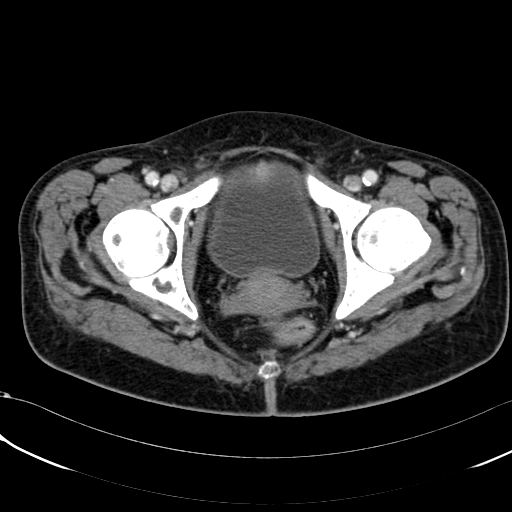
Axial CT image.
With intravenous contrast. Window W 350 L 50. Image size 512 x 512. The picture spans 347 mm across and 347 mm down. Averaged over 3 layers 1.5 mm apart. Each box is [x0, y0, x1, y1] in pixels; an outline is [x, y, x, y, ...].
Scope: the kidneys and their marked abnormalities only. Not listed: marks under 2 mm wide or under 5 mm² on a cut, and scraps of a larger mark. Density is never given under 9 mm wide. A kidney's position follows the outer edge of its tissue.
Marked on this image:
This slice is roughly 15 cm below the level of the kidneys and shows no kidney.